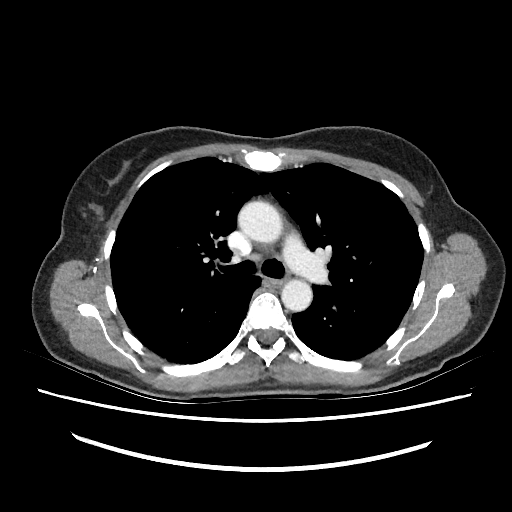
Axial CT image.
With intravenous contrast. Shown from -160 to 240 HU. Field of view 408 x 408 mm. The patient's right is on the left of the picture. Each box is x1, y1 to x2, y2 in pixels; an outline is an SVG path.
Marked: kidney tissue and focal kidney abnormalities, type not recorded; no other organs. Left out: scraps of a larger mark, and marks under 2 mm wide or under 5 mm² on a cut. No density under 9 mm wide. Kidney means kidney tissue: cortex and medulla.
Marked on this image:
No kidney is on this slice, which lies about 16 cm above the level of the kidneys.